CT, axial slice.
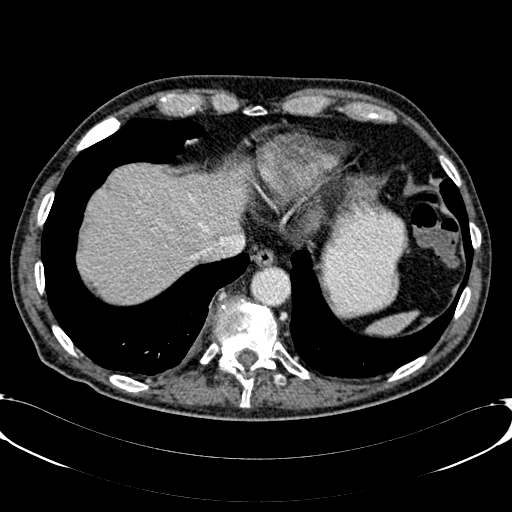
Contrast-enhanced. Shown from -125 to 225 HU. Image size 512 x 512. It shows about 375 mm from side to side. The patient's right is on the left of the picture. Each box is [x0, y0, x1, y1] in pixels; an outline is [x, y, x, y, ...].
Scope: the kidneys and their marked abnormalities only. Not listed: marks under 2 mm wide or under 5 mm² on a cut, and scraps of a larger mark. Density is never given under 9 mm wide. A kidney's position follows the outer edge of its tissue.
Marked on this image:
This slice is about 6 cm above the level of the kidneys and shows no kidney.